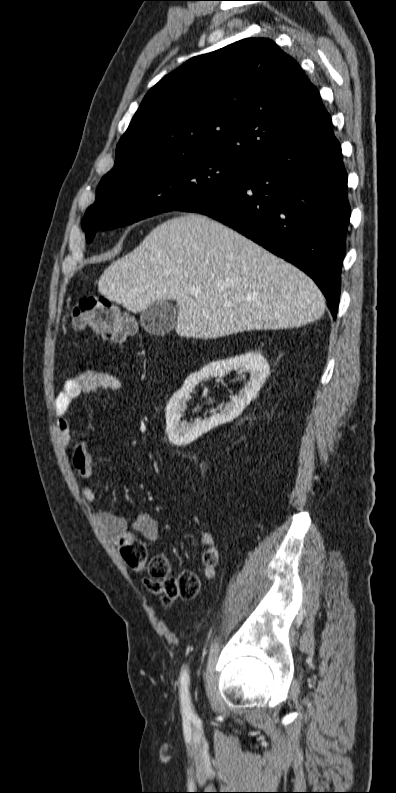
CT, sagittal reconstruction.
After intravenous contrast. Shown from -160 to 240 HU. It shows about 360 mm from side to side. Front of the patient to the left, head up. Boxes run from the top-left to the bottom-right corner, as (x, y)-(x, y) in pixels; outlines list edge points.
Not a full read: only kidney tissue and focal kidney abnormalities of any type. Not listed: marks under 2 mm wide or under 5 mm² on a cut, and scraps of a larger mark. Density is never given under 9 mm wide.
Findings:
Right kidney (163, 349)-(271, 449).
[{"finding": "focal abnormality", "kidney": "right", "notes": "seen only at its margin on this cut", "location": "(177, 418)-(184, 425)"}]